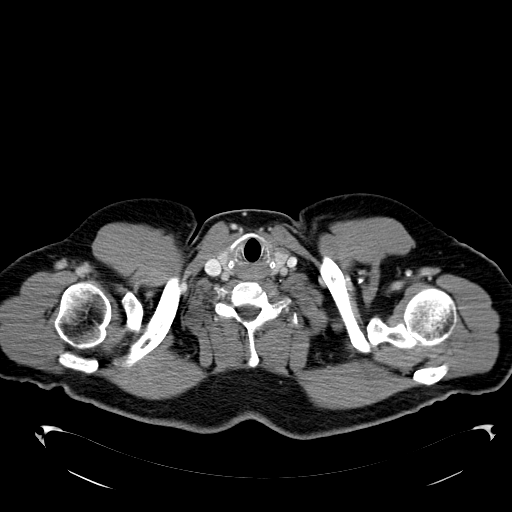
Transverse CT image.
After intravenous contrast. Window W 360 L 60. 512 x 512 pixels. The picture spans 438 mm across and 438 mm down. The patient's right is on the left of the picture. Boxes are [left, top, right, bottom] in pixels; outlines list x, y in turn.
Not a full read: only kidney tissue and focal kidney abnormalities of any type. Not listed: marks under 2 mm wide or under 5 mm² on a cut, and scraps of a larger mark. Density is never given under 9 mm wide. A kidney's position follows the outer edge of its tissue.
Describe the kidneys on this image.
No kidney is on this slice, which lies roughly 30 cm above the level of the kidneys.